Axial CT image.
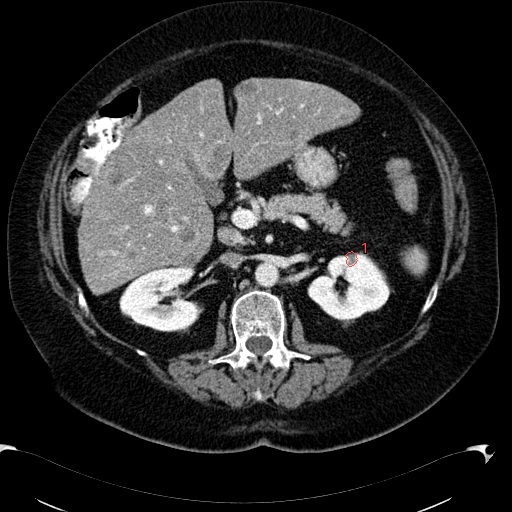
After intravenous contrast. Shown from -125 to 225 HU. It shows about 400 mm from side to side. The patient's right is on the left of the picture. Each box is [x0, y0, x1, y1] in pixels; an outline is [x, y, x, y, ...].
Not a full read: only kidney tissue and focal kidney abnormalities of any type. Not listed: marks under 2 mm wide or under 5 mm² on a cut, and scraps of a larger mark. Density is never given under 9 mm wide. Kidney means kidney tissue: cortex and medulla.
Right kidney [118, 267, 203, 334], cut through its interpolar region. Left kidney [306, 253, 391, 322].
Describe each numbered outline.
1. The left kidney has a focal lesion of 9 by 7 mm, anterior part.